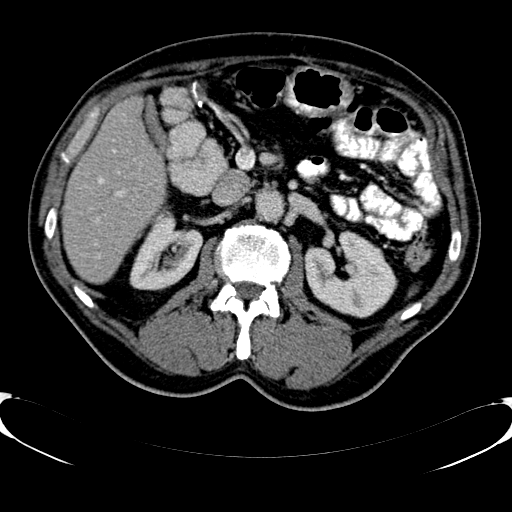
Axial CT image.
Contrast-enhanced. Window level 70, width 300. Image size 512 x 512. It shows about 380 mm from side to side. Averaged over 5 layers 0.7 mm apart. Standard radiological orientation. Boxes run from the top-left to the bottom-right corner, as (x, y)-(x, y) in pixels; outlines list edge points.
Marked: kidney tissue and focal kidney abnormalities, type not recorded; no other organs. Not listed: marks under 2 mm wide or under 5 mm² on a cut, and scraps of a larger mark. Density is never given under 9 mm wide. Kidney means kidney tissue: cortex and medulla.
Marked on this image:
Right kidney (128, 213)-(205, 292); the slice crosses its upper pole. Left kidney tissue: (303, 230)-(399, 319), at the level of its interpolar region.
No focal abnormality is marked in either kidney on this image.